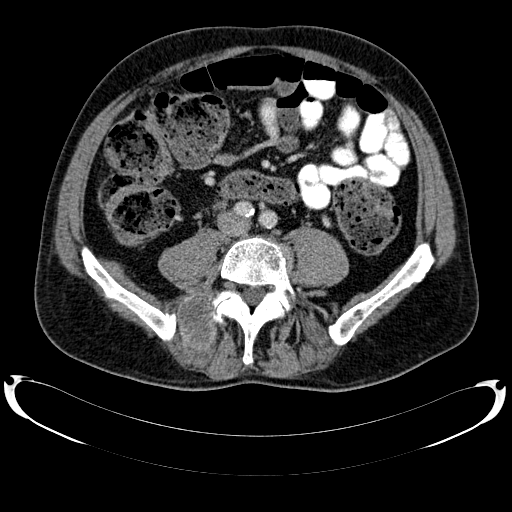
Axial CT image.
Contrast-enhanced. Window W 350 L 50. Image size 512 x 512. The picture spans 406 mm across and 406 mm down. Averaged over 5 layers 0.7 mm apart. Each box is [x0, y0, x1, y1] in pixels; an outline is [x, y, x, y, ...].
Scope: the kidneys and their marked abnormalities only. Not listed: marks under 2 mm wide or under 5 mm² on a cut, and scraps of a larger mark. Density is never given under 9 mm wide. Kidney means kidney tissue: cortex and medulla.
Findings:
This slice is less than 3 cm below the level of the kidneys and shows no kidney.